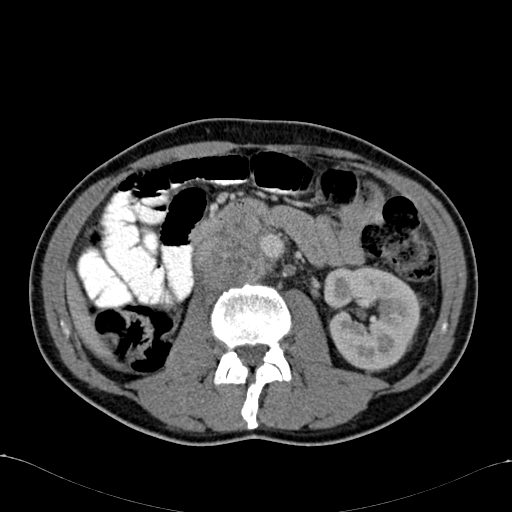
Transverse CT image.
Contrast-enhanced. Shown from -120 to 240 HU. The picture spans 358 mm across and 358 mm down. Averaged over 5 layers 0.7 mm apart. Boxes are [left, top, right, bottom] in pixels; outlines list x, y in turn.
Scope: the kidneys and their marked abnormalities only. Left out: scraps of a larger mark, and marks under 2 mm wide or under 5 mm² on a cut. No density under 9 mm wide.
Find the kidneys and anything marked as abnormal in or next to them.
There is no right kidney. Left kidney tissue: [323, 265, 422, 372].
No lesion is recorded in the left kidney on this cut.